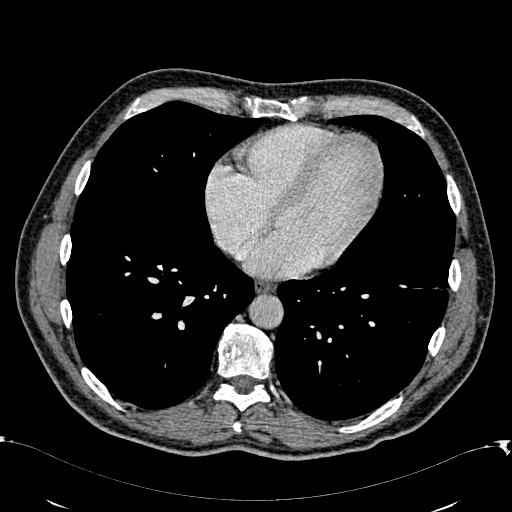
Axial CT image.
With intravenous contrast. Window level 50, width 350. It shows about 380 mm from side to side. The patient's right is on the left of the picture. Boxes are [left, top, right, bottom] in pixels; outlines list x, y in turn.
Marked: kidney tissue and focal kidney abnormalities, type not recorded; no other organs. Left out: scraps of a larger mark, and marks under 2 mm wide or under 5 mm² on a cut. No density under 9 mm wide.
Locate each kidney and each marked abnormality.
No kidney is on this slice, which lies about 6 cm above the level of the kidneys.